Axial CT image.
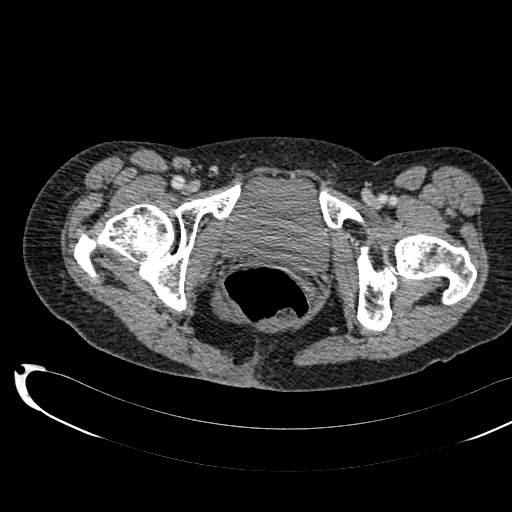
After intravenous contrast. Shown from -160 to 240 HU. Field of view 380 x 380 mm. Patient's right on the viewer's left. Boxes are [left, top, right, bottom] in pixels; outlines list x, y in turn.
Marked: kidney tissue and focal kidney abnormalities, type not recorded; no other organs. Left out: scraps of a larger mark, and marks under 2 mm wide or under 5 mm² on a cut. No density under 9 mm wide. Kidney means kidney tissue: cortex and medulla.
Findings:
The slice lies below the level of the kidneys, by roughly 21 cm; no kidney tissue is cut.